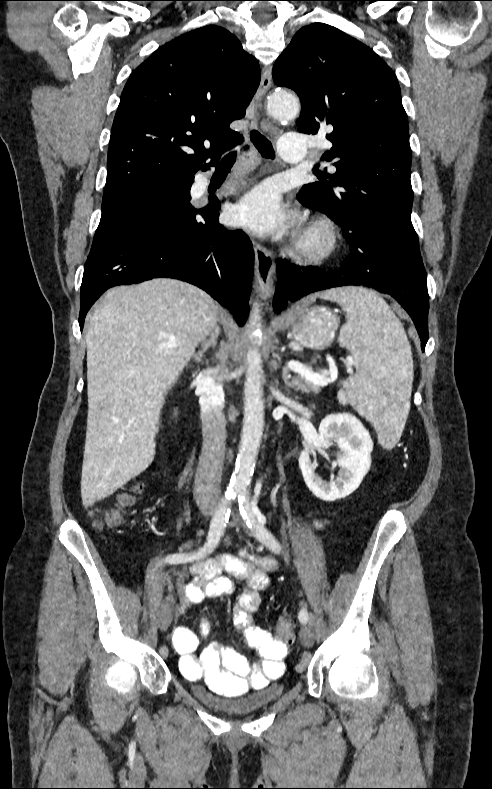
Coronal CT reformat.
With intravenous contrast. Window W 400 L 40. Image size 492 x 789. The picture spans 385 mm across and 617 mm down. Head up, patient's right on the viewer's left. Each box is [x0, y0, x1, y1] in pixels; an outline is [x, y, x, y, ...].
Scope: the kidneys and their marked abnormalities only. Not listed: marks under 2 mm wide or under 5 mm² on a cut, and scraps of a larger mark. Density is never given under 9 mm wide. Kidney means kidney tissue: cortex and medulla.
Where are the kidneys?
No right kidney on this image. The left renal parenchyma is at [297, 412, 375, 503].
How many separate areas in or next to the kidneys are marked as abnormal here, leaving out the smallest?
None.
No lesion is recorded in the left kidney on this cut.